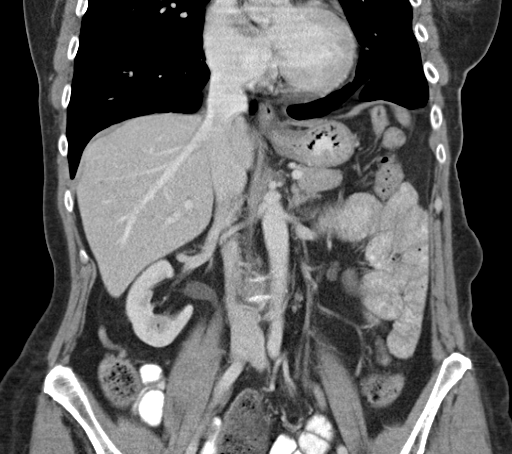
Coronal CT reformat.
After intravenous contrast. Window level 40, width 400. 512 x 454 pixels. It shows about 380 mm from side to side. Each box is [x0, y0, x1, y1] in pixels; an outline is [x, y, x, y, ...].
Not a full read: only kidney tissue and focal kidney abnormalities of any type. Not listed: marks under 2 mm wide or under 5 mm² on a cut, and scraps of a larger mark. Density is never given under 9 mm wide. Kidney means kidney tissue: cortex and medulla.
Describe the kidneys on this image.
Right kidney tissue: outline [160, 260, 167, 260, 171, 266, 172, 273, 169, 277, 164, 278, 152, 290, 151, 302, 154, 306, 154, 313, 159, 316, 174, 316, 186, 306, 192, 306, 193, 312, 186, 325, 170, 344, 165, 347, 154, 347, 145, 343, 136, 334, 127, 314, 127, 297, 132, 285, 141, 273]. The left kidney is not seen on this cut.
The right kidney shows no marked focal lesion here.